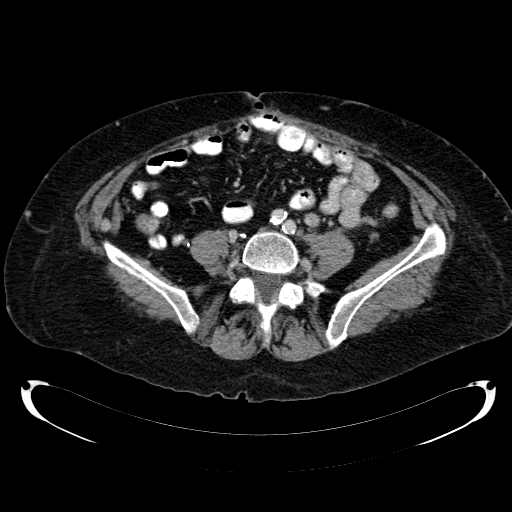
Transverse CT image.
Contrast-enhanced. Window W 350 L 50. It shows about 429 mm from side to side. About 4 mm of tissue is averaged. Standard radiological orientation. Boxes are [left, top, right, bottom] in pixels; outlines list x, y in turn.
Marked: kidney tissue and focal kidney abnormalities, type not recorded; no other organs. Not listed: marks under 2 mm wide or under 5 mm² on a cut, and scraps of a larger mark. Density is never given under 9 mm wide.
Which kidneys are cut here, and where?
No kidney is on this slice, which lies roughly 5 cm below the level of the kidney.
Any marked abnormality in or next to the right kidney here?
No.
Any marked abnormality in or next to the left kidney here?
No.